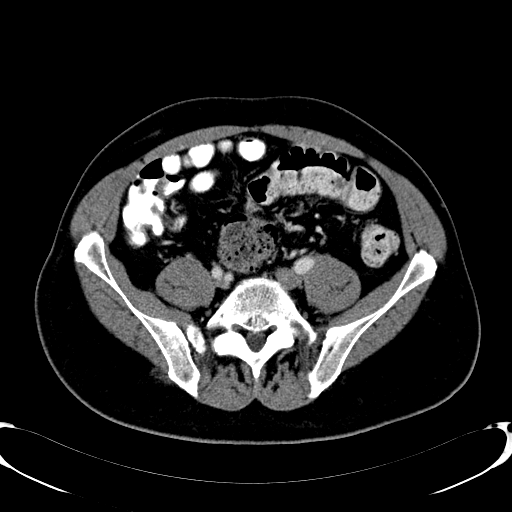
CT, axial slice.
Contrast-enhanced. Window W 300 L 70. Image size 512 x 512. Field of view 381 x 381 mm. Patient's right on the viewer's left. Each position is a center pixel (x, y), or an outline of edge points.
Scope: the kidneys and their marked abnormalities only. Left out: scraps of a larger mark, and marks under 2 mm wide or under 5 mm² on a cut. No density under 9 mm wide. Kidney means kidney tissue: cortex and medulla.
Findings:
The slice lies below the level of the kidneys, by about 8 cm; no kidney tissue is cut.